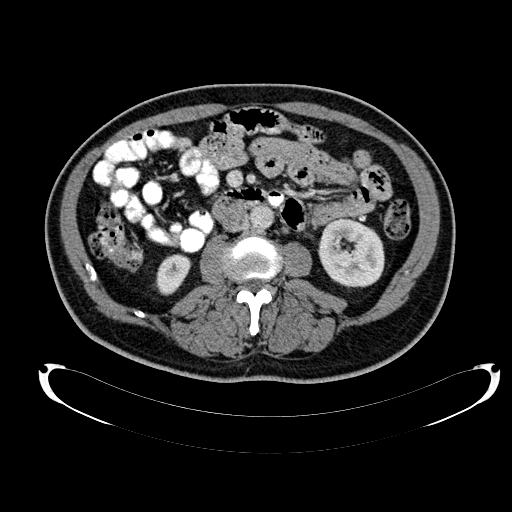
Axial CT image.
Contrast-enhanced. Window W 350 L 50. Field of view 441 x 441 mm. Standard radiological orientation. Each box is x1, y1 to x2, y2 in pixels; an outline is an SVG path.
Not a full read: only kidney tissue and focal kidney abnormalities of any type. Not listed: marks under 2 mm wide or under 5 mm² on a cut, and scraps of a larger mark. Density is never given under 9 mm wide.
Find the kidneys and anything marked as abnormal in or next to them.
Right kidney x1=155 y1=253 x2=192 y2=296, at the level of its lower pole. Left kidney tissue: x1=317 y1=217 x2=386 y2=289.
No focal abnormality is marked in either kidney on this image.